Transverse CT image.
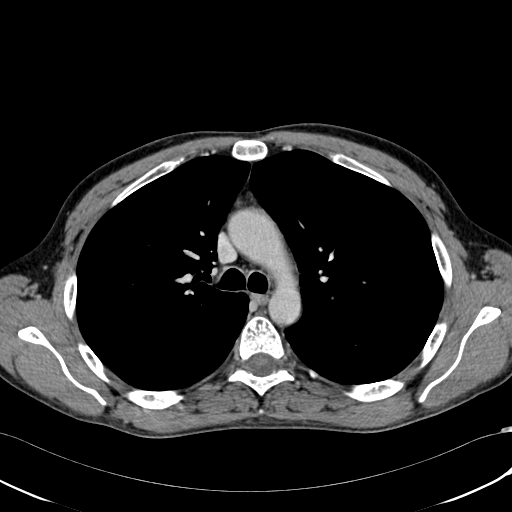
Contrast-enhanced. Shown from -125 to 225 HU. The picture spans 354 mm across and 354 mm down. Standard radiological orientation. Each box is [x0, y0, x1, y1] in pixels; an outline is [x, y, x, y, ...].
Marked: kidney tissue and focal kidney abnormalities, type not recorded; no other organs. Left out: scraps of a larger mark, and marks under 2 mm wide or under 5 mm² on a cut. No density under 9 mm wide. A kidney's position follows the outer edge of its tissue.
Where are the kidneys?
This slice is about 20 cm above the level of the kidneys and shows no kidney.
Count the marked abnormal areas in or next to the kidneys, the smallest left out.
None.